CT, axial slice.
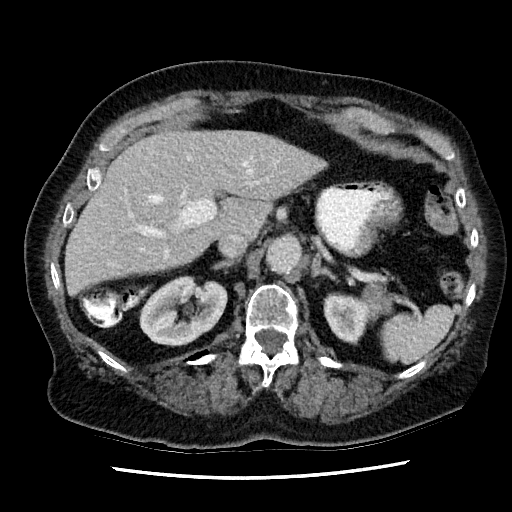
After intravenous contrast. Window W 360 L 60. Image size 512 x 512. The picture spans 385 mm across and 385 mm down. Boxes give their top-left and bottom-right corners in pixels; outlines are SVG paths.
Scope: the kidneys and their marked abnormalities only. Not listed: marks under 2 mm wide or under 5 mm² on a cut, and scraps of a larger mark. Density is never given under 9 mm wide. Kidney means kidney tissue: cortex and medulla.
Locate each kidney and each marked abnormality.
Right kidney tissue: outline M183 277H192L197 288L195 294L184 303L177 304L174 306V309L178 316V321L189 320L199 314L202 308L200 295L205 281H214L223 285L227 292L226 308L224 309L219 320L210 330L205 332L190 343L182 346H168L164 344H158L142 330L139 323L141 313L150 297L159 289L174 280Z. Left kidney tissue: outline M330 294H341L349 297H355L365 305L368 316L361 339L354 343L345 342L341 340L332 330L326 318V315H324L325 301L327 296Z, cut through its upper pole.
No focal abnormality is marked in either kidney on this image.